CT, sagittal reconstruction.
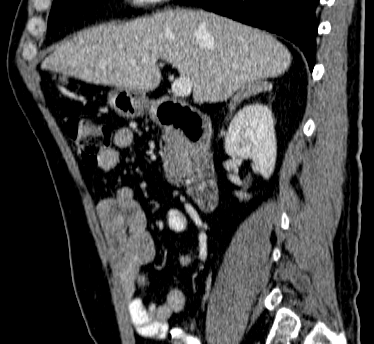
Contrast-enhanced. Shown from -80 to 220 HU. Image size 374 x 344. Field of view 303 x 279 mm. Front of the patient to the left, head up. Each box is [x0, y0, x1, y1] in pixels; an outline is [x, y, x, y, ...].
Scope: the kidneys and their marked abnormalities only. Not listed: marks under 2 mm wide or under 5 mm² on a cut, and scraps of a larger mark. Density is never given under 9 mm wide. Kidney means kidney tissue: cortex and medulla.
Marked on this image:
Right kidney tissue: in two parts, outline [252, 104, 266, 106, 270, 111, 273, 120, 273, 136, 275, 139, 275, 165, 268, 176, 262, 176, 259, 174, 256, 166, 243, 157, 231, 154, 225, 150, 226, 134, 234, 118, 242, 109] and [233, 189, 252, 202].
No focal abnormality is recorded in the right kidney on this cut.